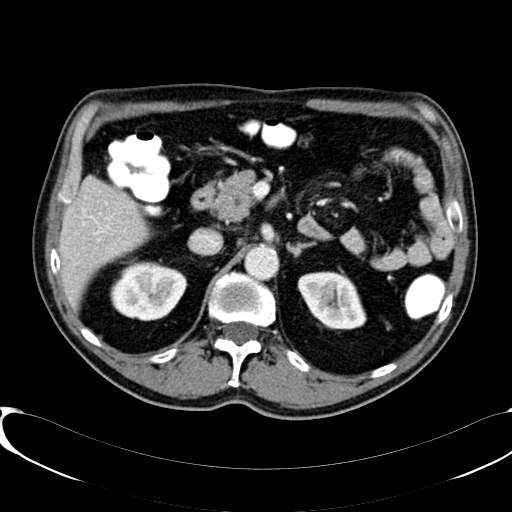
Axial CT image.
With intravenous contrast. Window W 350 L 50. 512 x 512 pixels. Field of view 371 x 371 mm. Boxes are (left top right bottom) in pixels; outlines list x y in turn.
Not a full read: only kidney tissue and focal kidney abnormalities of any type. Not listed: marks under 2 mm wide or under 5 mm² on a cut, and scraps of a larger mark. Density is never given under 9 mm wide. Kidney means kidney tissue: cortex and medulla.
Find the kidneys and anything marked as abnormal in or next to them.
Right kidney tissue: (111 262 189 323), cut through its upper pole. Left kidney tissue: (296 270 368 330), at the level of its upper pole.
No focal abnormality is marked in either kidney on this image.